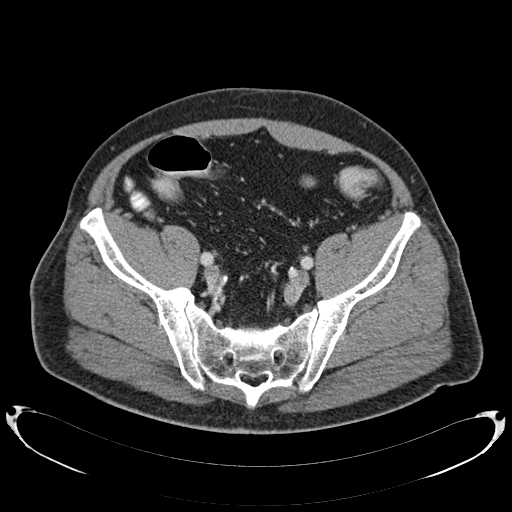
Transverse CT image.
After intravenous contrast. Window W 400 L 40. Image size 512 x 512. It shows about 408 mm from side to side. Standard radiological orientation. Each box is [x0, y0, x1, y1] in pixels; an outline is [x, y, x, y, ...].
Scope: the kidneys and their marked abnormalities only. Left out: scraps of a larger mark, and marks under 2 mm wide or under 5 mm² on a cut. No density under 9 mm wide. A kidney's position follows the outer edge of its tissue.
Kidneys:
No kidney is on this slice, which lies roughly 7 cm below the level of the kidneys.